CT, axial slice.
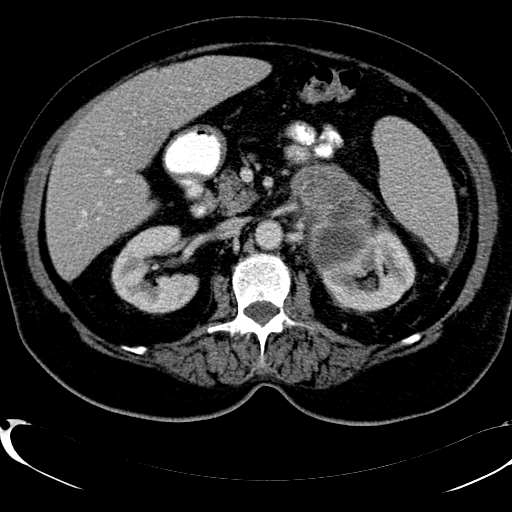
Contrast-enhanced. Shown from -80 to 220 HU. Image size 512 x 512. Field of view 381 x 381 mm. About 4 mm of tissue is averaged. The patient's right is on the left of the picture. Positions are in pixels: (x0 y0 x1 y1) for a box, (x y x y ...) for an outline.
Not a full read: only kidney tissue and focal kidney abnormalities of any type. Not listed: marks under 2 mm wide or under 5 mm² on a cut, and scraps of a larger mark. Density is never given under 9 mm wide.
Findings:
The right renal parenchyma is at (110 224 201 315); the slice crosses its middle third. Left kidney tissue: outline (376 233 392 234 396 238 398 238 402 243 404 248 409 253 411 261 414 265 414 284 400 298 400 300 397 301 395 304 389 306 388 308 373 310 372 312 359 312 358 310 347 308 346 306 341 305 329 293 329 291 325 288 323 281 321 280 322 272 334 266 344 264 353 259 363 250 364 247 367 246 367 242 372 237 376 236).
Mass next to the left kidney, 79 mm, outline (318 165 331 165 341 168 361 190 368 204 371 214 369 236 362 251 351 261 342 265 333 266 324 271 320 271 317 268 311 253 311 233 316 219 315 213 298 197 292 188 293 180 300 171 307 167); more likely adrenal than renal; about 50 HU inside, lower than the kidney tissue beside it (about 95 HU).
No focal abnormality is marked in the right kidney on this image.